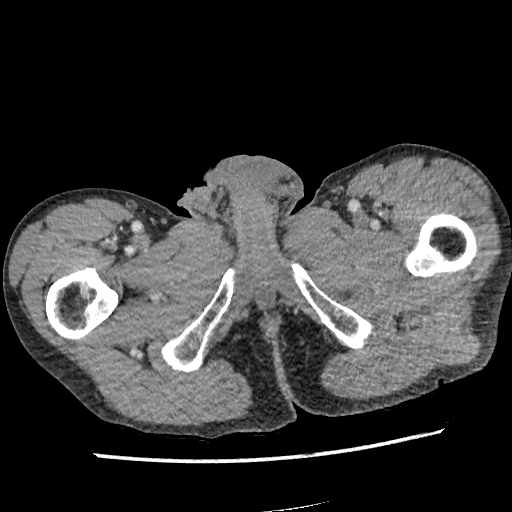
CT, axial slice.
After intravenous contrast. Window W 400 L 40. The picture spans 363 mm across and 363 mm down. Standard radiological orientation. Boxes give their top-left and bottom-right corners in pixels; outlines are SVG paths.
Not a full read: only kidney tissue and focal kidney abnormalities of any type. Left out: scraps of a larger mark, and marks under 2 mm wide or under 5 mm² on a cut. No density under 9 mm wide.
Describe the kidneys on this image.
No kidney is on this slice, which lies roughly 21 cm below the level of the kidneys.